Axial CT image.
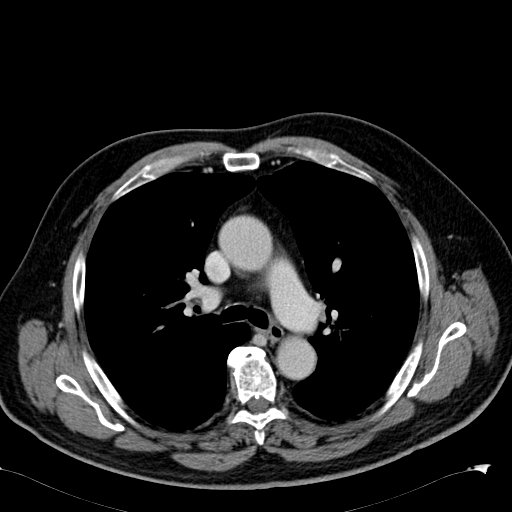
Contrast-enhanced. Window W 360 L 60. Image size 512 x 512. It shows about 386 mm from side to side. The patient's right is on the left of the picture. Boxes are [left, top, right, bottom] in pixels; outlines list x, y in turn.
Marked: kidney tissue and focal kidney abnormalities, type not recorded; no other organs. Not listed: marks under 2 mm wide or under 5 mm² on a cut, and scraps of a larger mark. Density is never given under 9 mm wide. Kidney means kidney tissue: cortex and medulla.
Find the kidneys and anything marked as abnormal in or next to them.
This slice is roughly 20 cm above the level of the kidney and shows no kidney.